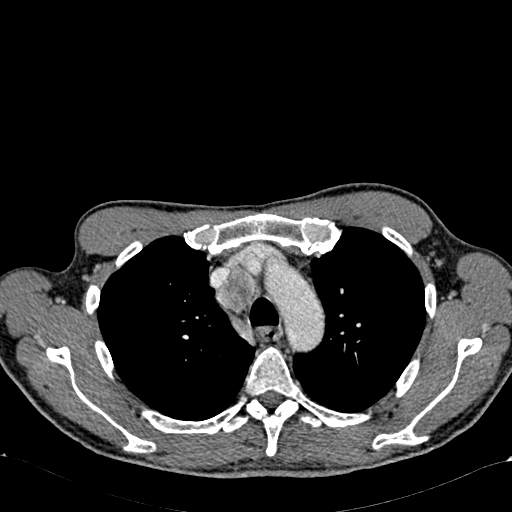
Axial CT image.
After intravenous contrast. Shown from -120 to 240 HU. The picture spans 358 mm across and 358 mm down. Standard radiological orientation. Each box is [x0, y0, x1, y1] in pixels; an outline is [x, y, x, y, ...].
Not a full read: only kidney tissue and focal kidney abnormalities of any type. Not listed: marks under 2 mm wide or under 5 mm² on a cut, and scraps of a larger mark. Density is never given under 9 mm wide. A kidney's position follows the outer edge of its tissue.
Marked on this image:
The slice lies above the level of the kidney, by roughly 21 cm; no kidney tissue is cut.